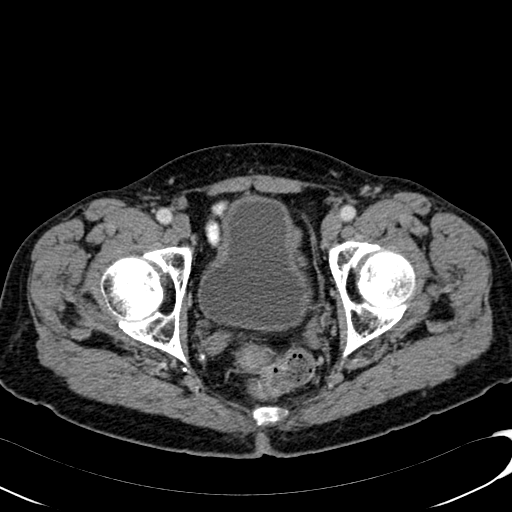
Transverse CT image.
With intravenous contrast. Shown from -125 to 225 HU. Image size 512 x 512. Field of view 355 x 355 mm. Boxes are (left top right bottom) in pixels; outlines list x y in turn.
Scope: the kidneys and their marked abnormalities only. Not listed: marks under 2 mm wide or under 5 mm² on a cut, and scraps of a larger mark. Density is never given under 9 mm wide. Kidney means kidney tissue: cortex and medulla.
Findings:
The slice lies below the level of the kidneys, by about 15 cm; no kidney tissue is cut.